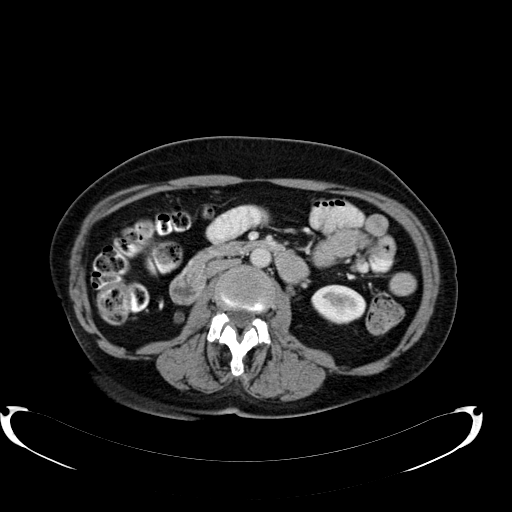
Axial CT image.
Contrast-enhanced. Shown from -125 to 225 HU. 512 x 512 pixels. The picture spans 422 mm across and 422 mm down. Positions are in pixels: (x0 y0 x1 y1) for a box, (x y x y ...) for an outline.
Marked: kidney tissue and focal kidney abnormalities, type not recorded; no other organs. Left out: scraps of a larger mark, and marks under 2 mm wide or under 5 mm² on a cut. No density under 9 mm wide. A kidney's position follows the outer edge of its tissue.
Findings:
The right kidney is not seen on this cut. Left kidney tissue: outline (329 285 346 286 347 288 357 292 364 298 364 313 359 318 353 320 352 322 340 324 331 322 330 320 323 317 313 307 312 297 315 292), at the level of its lower pole.
No lesion is recorded in the left kidney on this cut.